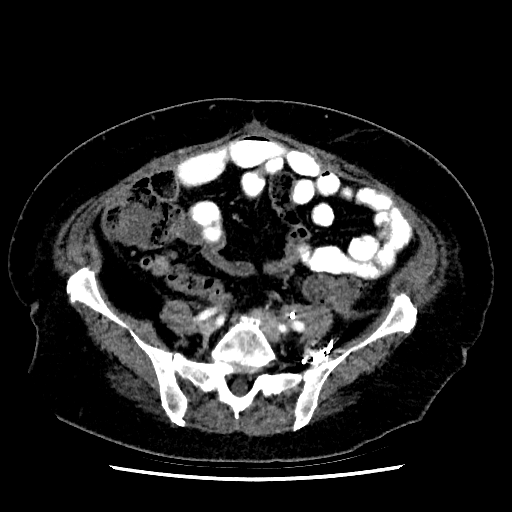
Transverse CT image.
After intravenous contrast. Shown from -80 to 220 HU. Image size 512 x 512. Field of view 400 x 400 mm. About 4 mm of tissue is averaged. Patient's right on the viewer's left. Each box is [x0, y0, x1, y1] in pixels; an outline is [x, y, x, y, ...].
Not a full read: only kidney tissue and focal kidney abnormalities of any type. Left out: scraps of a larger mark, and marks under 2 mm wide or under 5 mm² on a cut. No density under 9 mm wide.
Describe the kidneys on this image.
No kidney is on this slice, which lies roughly 5 cm below the level of the kidneys.